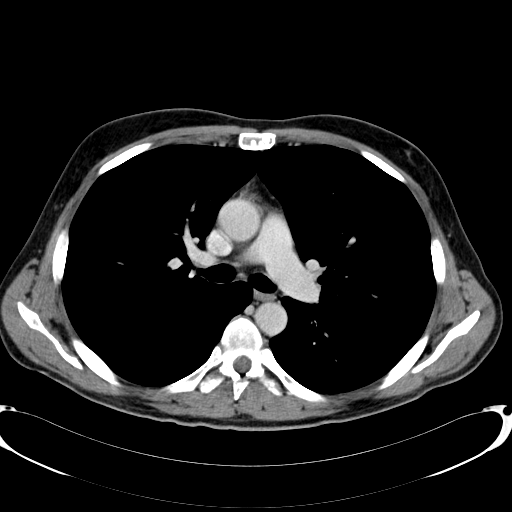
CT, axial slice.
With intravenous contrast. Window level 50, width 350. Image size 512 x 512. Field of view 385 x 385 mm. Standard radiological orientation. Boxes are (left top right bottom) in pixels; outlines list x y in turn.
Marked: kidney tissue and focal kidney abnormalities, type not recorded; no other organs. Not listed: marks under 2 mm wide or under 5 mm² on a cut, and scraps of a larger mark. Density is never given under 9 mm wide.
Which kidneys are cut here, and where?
The slice lies above the level of the kidneys, by about 18 cm; no kidney tissue is cut.
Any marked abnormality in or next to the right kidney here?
No.
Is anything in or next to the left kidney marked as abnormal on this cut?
No.